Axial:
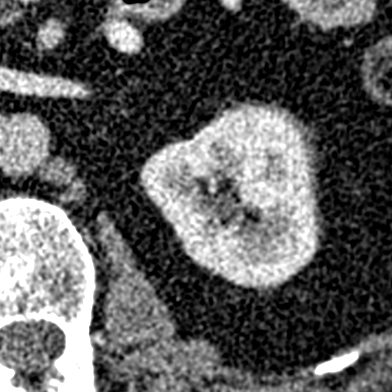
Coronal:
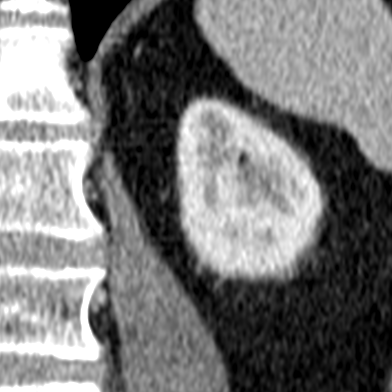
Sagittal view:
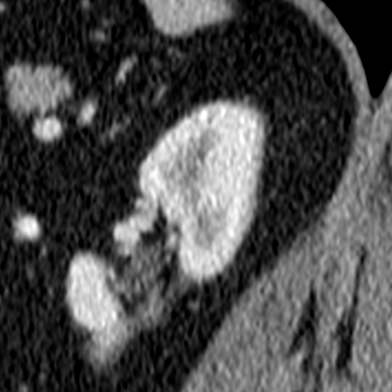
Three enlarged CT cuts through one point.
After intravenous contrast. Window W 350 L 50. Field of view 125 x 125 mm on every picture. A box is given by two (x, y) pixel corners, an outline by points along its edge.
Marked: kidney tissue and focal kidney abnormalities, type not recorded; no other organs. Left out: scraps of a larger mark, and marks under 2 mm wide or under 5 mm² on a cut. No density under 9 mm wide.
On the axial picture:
Left kidney (138, 103)-(322, 290).
The left kidney shows no marked lesion here.
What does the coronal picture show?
The left renal parenchyma is at (173, 91)-(327, 282).
The left kidney shows no marked lesion here.
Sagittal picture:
Left kidney tissue: in two parts, outline (80, 255) (93, 256) (103, 264) (108, 272) (111, 288) (117, 298) (126, 322) (121, 342) (110, 350) (97, 349) (92, 334) (78, 323) (70, 307) (68, 281) (71, 266) and outline (215, 100) (245, 102) (258, 115) (261, 121) (262, 134) (258, 176) (255, 183) (255, 196) (250, 219) (233, 254) (233, 258) (211, 277) (201, 280) (189, 280) (182, 277) (179, 268) (180, 239) (175, 227) (168, 220) (164, 210) (159, 205) (148, 204) (142, 201) (139, 174) (144, 158) (169, 128) (192, 110).
No focal abnormality is marked in the left kidney on this image.